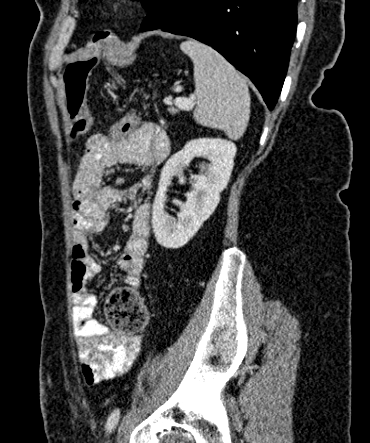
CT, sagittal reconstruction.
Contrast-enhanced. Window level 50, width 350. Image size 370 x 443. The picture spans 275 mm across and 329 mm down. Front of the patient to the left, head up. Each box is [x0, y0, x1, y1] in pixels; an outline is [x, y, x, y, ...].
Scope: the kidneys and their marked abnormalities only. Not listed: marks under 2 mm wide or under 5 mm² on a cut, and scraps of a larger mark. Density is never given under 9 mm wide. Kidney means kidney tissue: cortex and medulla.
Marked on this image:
Left kidney [150, 138, 238, 250].
The left kidney shows no marked focal lesion here.